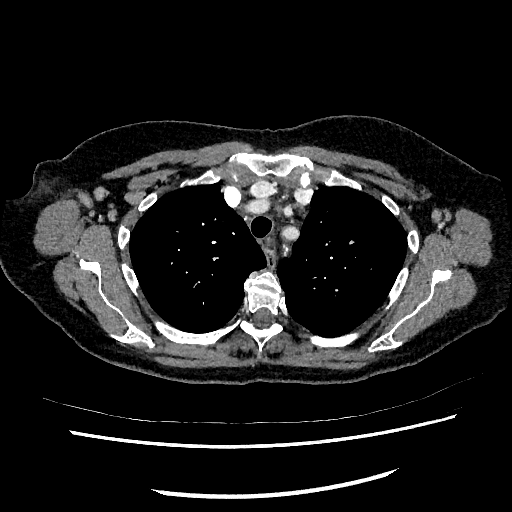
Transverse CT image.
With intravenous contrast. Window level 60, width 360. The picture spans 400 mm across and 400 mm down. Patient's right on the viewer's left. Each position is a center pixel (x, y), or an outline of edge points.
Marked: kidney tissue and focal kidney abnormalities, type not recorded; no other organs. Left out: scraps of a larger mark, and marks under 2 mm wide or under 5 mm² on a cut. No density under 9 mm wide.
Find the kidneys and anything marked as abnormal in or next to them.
This slice is about 19 cm above the level of the kidneys and shows no kidney.